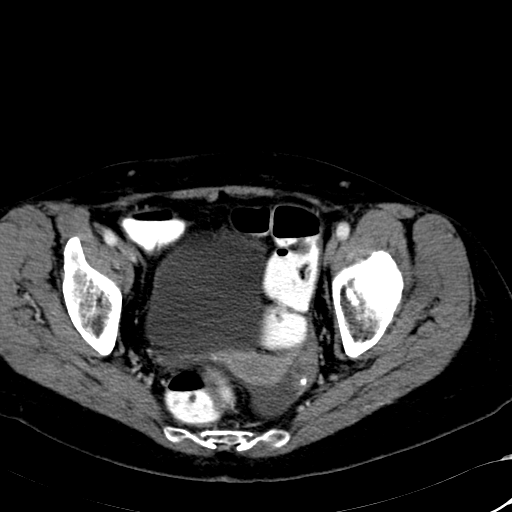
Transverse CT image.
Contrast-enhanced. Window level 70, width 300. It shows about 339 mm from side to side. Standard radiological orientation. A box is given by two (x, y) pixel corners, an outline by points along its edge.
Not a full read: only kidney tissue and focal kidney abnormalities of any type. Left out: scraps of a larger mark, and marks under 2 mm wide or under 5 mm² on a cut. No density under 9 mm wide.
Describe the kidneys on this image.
The slice lies below the level of the kidney, by roughly 14 cm; no kidney tissue is cut.